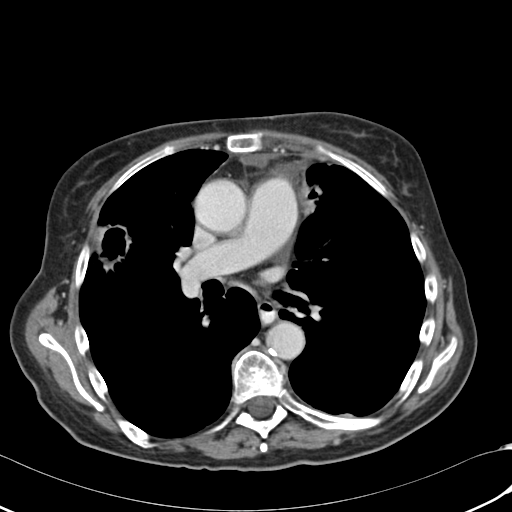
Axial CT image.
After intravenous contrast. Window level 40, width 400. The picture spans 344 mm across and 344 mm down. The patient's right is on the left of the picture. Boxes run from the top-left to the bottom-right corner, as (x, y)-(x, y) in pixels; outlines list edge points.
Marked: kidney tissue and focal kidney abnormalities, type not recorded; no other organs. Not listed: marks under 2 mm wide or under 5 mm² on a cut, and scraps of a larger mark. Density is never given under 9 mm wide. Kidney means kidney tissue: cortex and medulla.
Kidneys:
The slice lies above the level of the kidneys, by roughly 12 cm; no kidney tissue is cut.